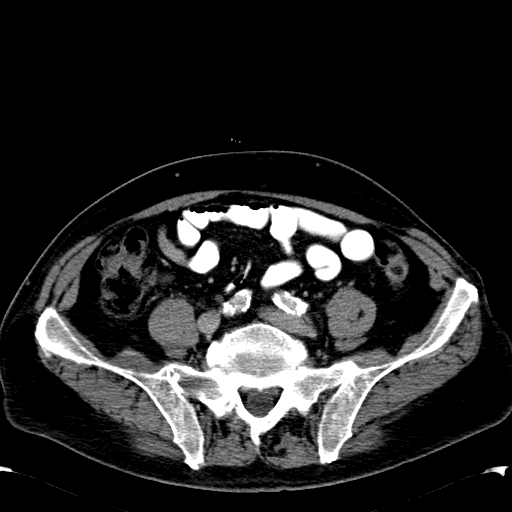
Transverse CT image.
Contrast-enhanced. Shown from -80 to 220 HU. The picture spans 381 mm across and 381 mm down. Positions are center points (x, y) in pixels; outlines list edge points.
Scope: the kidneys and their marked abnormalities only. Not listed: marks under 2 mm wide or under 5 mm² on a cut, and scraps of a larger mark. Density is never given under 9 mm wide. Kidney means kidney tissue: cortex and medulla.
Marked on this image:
This slice is about 7 cm below the level of the kidneys and shows no kidney.